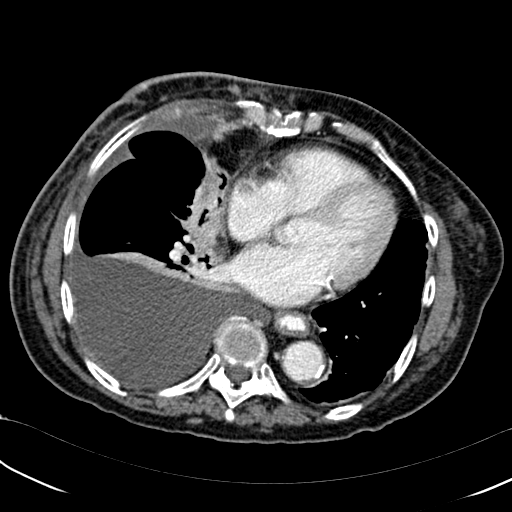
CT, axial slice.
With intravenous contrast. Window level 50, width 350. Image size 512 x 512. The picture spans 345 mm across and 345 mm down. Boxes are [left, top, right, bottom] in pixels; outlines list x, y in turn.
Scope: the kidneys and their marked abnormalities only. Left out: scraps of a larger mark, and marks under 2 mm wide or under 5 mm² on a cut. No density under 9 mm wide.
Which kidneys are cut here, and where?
No kidney is on this slice, which lies roughly 8 cm above the level of the kidney.
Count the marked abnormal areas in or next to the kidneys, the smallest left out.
None.